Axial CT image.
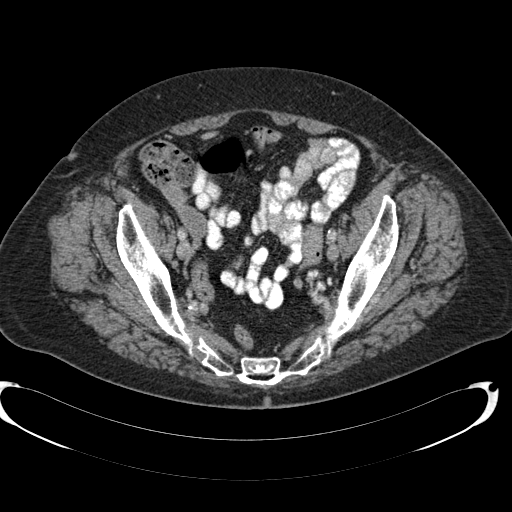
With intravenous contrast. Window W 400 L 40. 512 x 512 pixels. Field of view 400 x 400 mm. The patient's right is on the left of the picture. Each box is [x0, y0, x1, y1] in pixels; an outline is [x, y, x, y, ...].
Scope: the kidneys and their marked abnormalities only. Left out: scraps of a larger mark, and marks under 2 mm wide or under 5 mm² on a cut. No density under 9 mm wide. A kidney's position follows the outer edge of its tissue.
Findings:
No kidney is on this slice, which lies roughly 8 cm below the level of the kidneys.